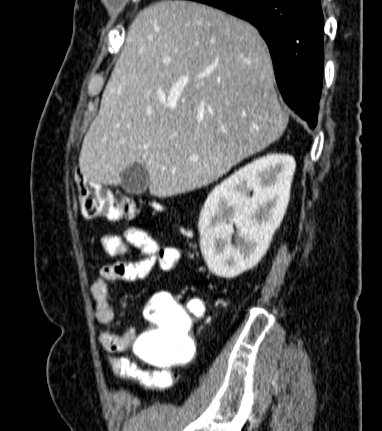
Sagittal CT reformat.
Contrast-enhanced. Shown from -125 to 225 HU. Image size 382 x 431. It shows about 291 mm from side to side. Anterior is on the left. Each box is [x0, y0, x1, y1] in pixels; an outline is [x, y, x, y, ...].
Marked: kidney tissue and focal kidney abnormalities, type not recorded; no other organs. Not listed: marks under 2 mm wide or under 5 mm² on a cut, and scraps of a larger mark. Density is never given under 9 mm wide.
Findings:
Right kidney [196, 152, 298, 280].
No focal abnormality is marked in the right kidney on this image.